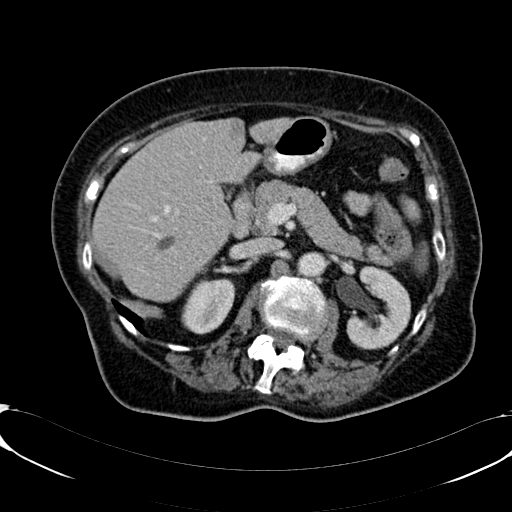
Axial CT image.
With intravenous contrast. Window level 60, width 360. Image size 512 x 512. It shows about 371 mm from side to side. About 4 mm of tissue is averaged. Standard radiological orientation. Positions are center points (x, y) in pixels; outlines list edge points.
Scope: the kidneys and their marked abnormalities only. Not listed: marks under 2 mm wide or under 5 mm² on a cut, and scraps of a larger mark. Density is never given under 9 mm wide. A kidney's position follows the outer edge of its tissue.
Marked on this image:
Right kidney tissue: outline (221, 279) (230, 281) (235, 291) (234, 304) (229, 314) (222, 325) (213, 332) (209, 334) (197, 334) (192, 332) (186, 327) (183, 322) (183, 306) (185, 301) (199, 282) (203, 280) (213, 281), cut through its upper third. Left kidney tissue: outline (369, 266) (381, 269) (396, 278) (406, 289) (411, 298) (411, 316) (404, 332) (392, 344) (386, 348) (378, 350) (363, 349) (351, 342) (347, 335) (347, 323) (351, 317) (357, 317) (361, 319) (363, 322) (376, 328) (379, 326) (379, 315) (387, 314) (387, 309) (385, 304) (379, 298) (372, 295) (361, 282) (361, 270), at the level of its middle third.
No abnormality is recorded in either kidney on this cut.